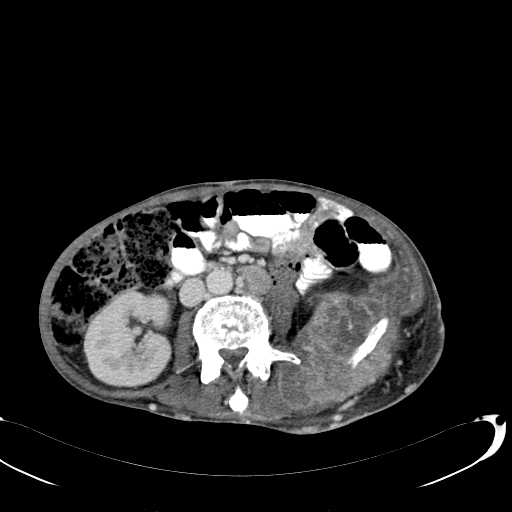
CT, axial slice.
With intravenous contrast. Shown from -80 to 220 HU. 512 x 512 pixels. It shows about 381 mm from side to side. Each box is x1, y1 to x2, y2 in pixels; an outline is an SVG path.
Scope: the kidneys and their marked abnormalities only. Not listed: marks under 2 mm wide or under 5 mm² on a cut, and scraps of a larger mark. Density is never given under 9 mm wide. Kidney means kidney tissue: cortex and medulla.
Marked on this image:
Right kidney tissue: x1=83 y1=289 x2=173 y2=389; the slice crosses its interpolar region. There is no left kidney.
The right kidney shows no marked focal abnormality here.